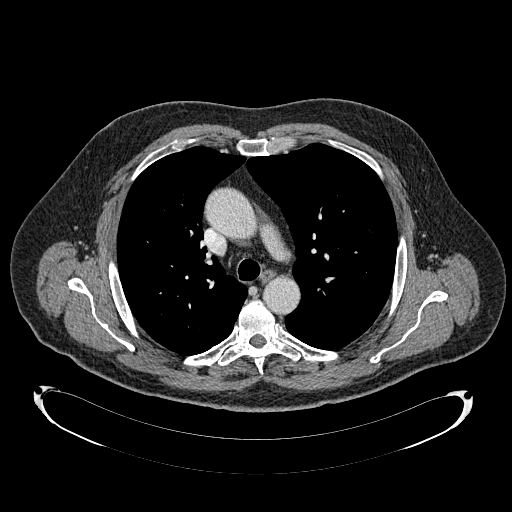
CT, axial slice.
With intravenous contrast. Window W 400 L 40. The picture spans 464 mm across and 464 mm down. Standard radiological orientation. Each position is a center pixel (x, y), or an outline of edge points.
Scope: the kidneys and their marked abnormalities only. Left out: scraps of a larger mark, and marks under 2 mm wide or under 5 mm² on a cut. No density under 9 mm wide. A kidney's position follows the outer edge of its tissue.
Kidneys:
The slice lies above the level of the kidneys, by about 19 cm; no kidney tissue is cut.